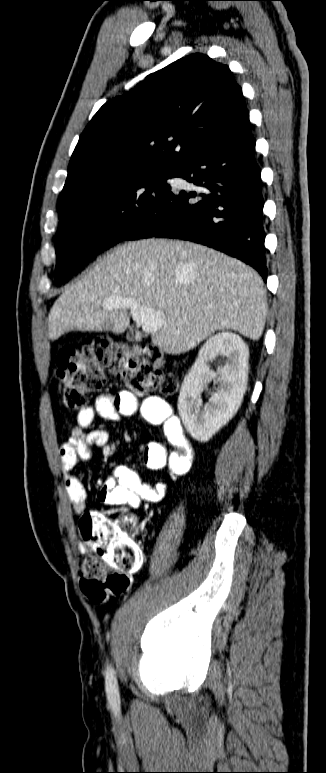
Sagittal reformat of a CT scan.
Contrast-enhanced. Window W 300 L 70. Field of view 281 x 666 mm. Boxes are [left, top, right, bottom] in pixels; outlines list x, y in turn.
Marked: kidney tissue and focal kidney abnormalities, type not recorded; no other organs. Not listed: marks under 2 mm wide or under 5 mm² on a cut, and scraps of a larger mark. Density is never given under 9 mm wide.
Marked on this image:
The right renal parenchyma is at [176, 329, 251, 444].